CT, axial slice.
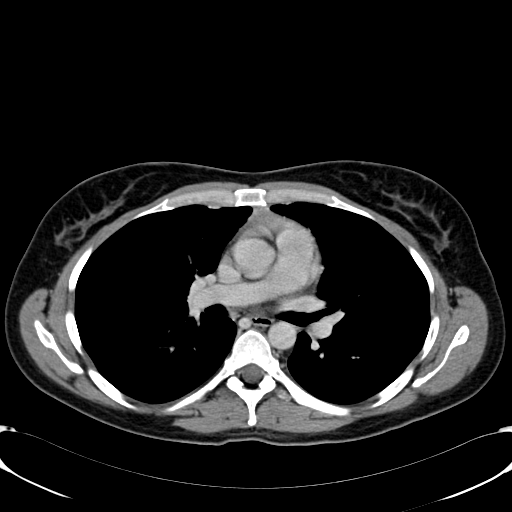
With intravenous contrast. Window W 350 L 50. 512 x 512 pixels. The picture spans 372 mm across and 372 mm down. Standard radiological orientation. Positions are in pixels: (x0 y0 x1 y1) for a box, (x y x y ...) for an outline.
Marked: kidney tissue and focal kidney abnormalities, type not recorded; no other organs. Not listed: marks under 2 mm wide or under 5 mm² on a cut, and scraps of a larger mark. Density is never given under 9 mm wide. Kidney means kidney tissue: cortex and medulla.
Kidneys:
This slice is about 11 cm above the level of the kidneys and shows no kidney.